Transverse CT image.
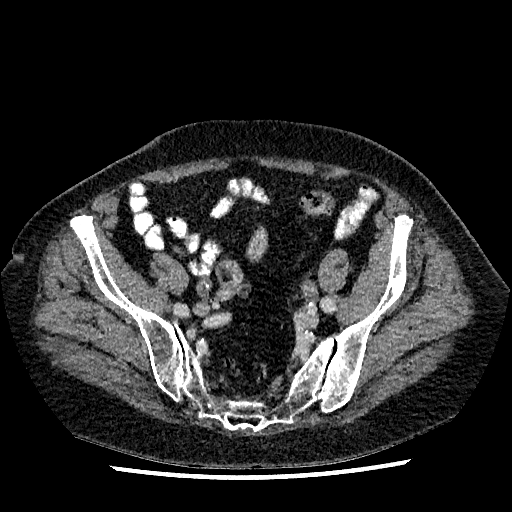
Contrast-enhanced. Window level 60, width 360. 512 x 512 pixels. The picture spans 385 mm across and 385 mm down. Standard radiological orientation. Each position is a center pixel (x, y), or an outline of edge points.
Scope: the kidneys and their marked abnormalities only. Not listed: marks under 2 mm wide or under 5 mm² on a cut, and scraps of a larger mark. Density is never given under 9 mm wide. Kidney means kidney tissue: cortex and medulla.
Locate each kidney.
This slice is roughly 10 cm below the level of the kidneys and shows no kidney.
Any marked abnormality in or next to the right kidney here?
No.
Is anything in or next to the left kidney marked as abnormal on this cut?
No.